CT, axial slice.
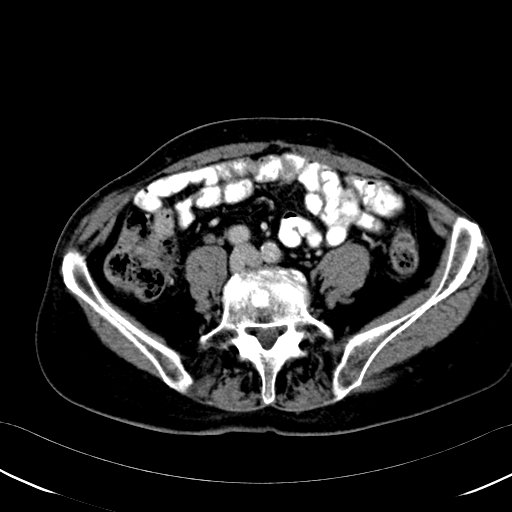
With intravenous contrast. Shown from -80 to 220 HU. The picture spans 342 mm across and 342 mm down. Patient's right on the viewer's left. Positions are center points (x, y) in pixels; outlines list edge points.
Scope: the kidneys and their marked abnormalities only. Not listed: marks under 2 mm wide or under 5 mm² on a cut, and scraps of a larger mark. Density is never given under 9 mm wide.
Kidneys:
No kidney is on this slice, which lies roughly 3 cm below the level of the kidneys.